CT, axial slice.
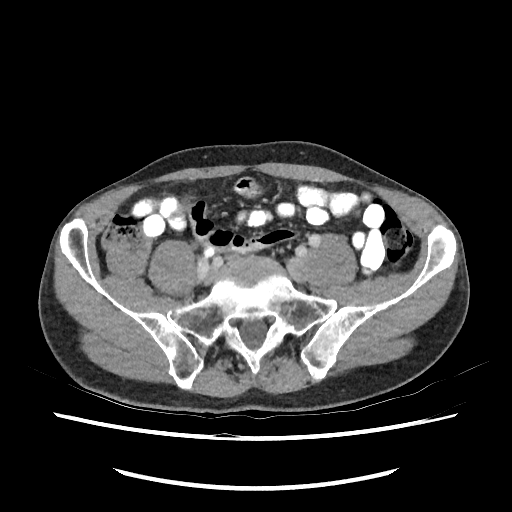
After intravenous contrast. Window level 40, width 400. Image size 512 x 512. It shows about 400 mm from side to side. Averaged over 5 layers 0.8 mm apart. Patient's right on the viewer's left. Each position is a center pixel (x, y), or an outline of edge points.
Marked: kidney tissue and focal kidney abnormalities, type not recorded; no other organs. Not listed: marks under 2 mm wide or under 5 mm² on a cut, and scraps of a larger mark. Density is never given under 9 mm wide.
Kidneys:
No kidney is on this slice, which lies about 8 cm below the level of the kidneys.